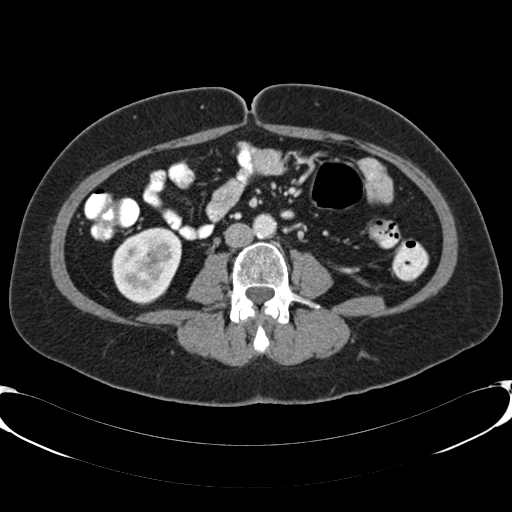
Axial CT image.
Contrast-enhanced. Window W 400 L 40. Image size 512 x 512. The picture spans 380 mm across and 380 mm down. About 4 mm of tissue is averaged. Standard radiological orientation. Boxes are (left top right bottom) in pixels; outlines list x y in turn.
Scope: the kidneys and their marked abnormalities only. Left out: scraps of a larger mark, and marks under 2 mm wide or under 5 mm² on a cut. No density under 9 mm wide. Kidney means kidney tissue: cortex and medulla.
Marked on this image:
Right kidney (110 225 184 307), cut through its lower pole. The left kidney is not seen on this cut.
No focal abnormality is marked in the right kidney on this image.